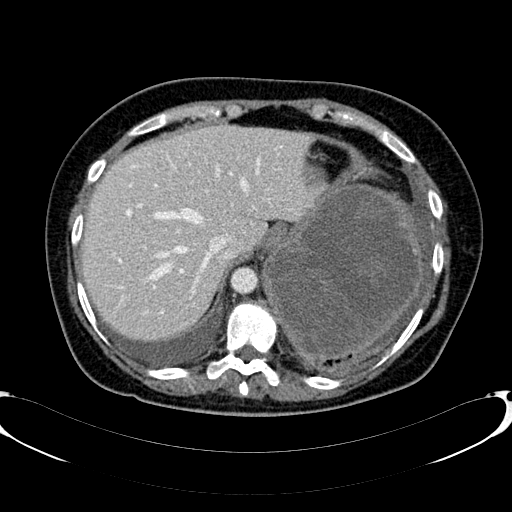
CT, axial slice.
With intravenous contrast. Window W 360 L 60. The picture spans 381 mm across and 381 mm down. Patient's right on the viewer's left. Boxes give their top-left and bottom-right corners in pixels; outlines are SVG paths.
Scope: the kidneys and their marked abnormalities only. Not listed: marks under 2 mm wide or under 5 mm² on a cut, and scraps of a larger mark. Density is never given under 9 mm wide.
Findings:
No kidney is on this slice, which lies less than 3 cm above the level of the kidneys.